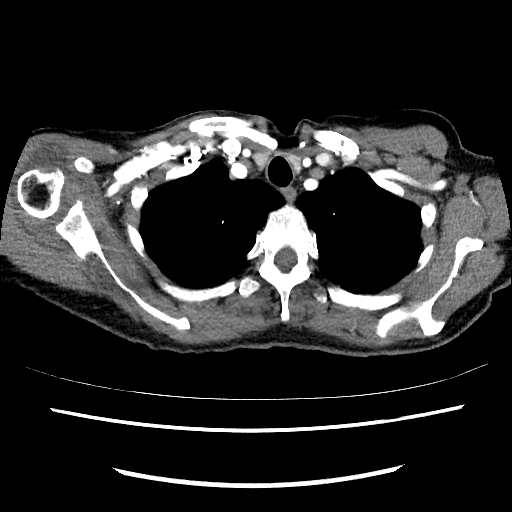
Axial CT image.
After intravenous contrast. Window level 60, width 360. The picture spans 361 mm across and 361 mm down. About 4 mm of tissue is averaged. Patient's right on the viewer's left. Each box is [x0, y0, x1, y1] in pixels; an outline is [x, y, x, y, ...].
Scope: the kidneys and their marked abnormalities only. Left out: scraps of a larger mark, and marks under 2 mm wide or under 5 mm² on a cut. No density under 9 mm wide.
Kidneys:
No kidney is on this slice, which lies roughly 20 cm above the level of the kidneys.